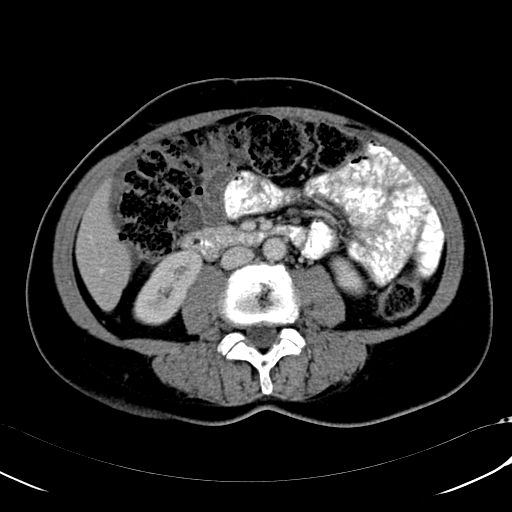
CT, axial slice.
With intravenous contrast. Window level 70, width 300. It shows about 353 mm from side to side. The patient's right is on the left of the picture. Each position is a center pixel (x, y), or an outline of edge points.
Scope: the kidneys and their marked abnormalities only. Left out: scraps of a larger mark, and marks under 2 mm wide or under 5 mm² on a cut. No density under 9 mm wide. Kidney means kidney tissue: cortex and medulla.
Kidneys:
Right kidney tissue: outline (176, 252) (197, 253) (201, 258) (201, 267) (199, 272) (189, 286) (186, 293) (186, 298) (180, 308) (168, 320) (156, 324) (144, 324) (140, 322) (135, 315) (135, 308) (138, 297) (157, 266) (163, 260), cut through its lower third. Left kidney tissue: outline (338, 258) (345, 259) (349, 262) (363, 279) (364, 287) (361, 293) (359, 294) (349, 293) (338, 283) (334, 274) (334, 266) (333, 265) (334, 261); the slice crosses its lower third.
No focal abnormality is marked in either kidney on this image.